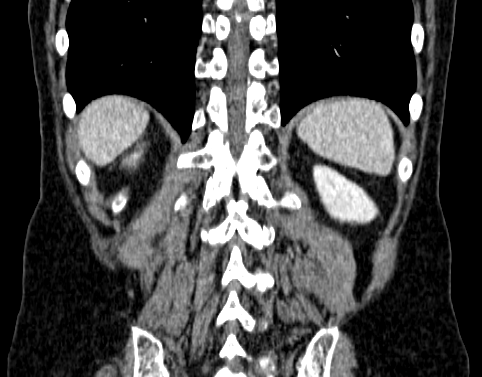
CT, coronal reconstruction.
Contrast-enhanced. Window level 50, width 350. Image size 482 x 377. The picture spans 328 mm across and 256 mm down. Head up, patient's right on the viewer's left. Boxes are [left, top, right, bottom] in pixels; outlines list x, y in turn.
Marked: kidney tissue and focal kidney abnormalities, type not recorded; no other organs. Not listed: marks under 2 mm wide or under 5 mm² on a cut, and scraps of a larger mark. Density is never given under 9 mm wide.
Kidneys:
Right kidney tissue: [121, 149, 145, 170]. Left kidney tissue: [313, 164, 378, 223].
No focal abnormality is marked in either kidney on this image.